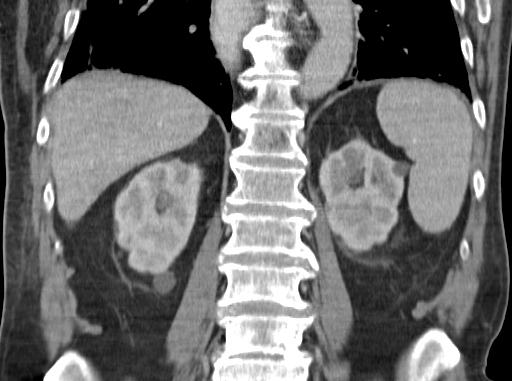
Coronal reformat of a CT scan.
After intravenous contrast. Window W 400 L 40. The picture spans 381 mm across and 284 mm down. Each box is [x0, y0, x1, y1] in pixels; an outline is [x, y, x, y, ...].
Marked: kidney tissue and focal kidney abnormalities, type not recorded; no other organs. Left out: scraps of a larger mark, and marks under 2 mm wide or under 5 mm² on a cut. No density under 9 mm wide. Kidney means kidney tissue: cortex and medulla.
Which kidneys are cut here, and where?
Right kidney tissue: outline [175, 159, 181, 159, 184, 163, 196, 163, 201, 171, 198, 204, 196, 210, 197, 215, 193, 228, 191, 230, 190, 237, 184, 249, 176, 257, 168, 270, 154, 278, 152, 273, 138, 271, 129, 265, 128, 254, 118, 244, 119, 229, 115, 223, 113, 212, 116, 198, 143, 167, 151, 163, 155, 163, 157, 161, 171, 161]. Left kidney tissue: outline [361, 138, 364, 139, 374, 149, 383, 152, 392, 161, 399, 162, 393, 171, 398, 177, 403, 178, 404, 189, 398, 204, 398, 221, 389, 233, 386, 240, 381, 245, 374, 248, 364, 251, 356, 251, 347, 245, 343, 241, 342, 237, 334, 232, 330, 227, 327, 218, 327, 210, 330, 209, 325, 207, 325, 196, 322, 191, 319, 176, 320, 166, 329, 153, 338, 150, 352, 139].
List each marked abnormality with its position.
17 x 15 mm abnormality of the right kidney, lower pole, outline [163, 272, 172, 272, 174, 276, 173, 287, 168, 293, 160, 292, 154, 286, 155, 277]; about 20 HU inside, close to water in density.
Abnormality of the left kidney, at [326, 206, 332, 212]; under 5 mm on this cut.
The left kidney has an abnormality of 12 x 10 mm, lateral upper pole, at [392, 161, 409, 178]; average density 10 HU, close to water in density.